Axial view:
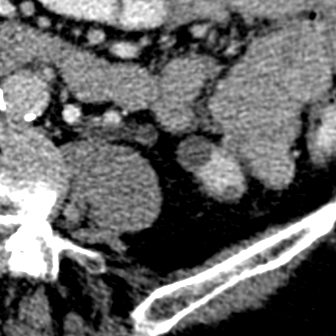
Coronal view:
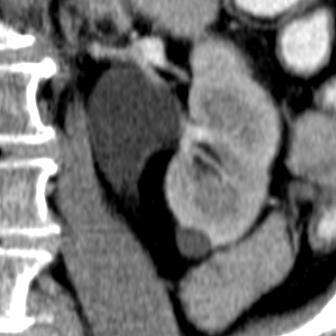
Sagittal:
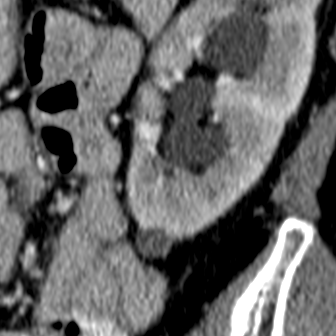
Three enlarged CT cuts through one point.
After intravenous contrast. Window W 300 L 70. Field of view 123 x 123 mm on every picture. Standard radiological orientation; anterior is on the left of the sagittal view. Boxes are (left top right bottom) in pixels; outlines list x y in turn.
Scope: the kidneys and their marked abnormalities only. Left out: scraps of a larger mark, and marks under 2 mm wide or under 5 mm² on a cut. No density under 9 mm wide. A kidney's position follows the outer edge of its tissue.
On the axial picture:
Left kidney tissue: outline (214 144 220 145 225 151 232 153 236 160 240 163 242 170 246 173 246 193 243 194 236 203 221 203 219 199 208 197 194 180 194 173 203 164 209 161 213 152), cut through its lower pole.
- Focal abnormality of the left kidney, anteromedial part, 14 by 12 mm, at (176 135 215 174); average density 25 HU, hypodense to the adjacent parenchyma (115 HU).
- 6 by 4 mm focal abnormality of the left kidney, at (223 184 240 199).
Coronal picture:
Left kidney tissue: outline (204 37 219 37 224 39 247 60 254 79 267 92 278 108 280 115 280 143 278 153 270 169 270 180 266 202 249 229 231 244 222 246 215 251 211 250 211 240 201 230 177 223 168 204 165 188 169 165 181 148 202 148 207 154 211 152 211 150 202 142 204 129 195 121 189 107 189 92 194 79 190 59 198 41).
- Focal abnormality of the left kidney, medial lower pole, 14 by 12 mm, at (174 223 214 260).
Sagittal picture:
Left kidney tissue: in two parts, outline (196 0 321 0 317 13 317 47 314 60 312 62 310 78 306 84 304 96 299 103 298 109 285 126 282 137 273 152 270 162 252 187 219 220 215 221 207 229 192 237 183 239 179 242 173 242 167 237 162 229 156 229 151 226 140 228 133 218 126 194 126 182 133 153 134 139 137 135 141 135 148 146 156 148 159 162 169 173 203 171 206 166 221 152 224 145 224 133 222 125 213 117 213 100 217 94 219 81 225 73 237 77 242 77 250 72 262 57 265 40 265 23 261 16 253 9 239 8 224 17 211 36 202 37 196 41 190 64 184 73 171 73 165 76 154 74 150 65 151 57 162 40 167 36 172 22 187 13 194 6) and (134 79 165 121) (cut off by the picture's edge).
The left kidney has a focal abnormality of 14 by 12 mm, anterior lower pole, at (136 224 173 260).
Axial (176 135 215 174), coronal (174 223 214 260) and sagittal (136 224 173 260) show the same focal abnormality: left kidney, lower pole, 13 mm wide, 13 mm deep and 12 mm tall on these cuts.